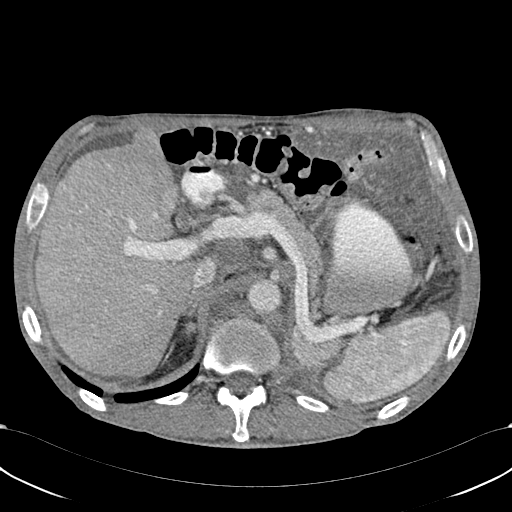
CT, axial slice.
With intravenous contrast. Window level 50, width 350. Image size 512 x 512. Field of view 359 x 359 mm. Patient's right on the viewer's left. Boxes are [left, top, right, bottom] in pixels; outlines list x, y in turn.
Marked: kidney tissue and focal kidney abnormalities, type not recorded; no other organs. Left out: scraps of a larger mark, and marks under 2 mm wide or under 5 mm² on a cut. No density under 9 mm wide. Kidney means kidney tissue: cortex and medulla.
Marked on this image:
No kidney is on this slice, which lies less than 3 cm above the level of the kidney.